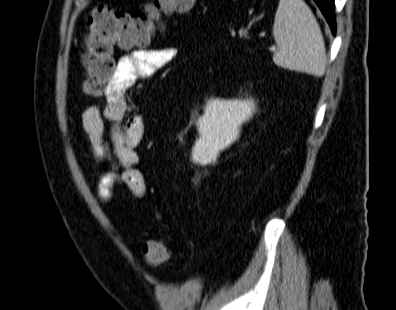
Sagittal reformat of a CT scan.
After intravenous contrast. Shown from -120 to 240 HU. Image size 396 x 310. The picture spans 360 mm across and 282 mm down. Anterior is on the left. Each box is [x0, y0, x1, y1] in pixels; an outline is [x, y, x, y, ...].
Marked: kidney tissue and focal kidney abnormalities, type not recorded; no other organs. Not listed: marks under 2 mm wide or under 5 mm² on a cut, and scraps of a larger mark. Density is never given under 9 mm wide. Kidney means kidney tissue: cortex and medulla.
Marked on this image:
Left kidney tissue: [190, 96, 257, 167].
No focal abnormality is marked in the left kidney on this image.